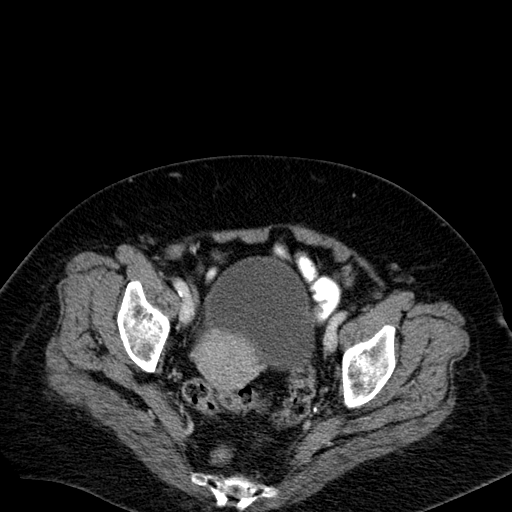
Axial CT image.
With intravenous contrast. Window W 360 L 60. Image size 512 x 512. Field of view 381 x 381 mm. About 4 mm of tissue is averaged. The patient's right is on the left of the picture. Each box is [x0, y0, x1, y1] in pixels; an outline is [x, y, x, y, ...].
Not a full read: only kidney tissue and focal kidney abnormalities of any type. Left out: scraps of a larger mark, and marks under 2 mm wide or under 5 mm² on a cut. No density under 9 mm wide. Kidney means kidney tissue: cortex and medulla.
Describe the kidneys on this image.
No kidney is on this slice, which lies roughly 12 cm below the level of the kidneys.